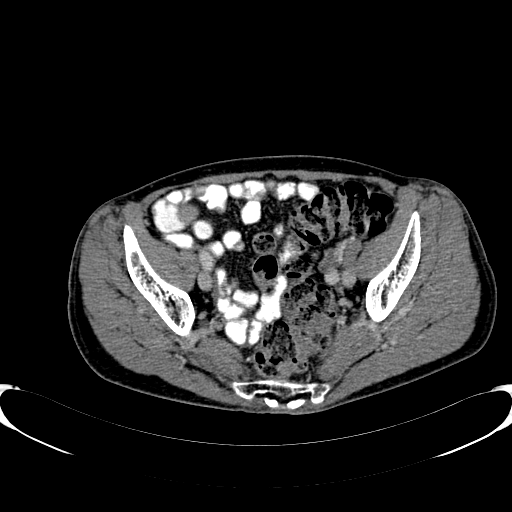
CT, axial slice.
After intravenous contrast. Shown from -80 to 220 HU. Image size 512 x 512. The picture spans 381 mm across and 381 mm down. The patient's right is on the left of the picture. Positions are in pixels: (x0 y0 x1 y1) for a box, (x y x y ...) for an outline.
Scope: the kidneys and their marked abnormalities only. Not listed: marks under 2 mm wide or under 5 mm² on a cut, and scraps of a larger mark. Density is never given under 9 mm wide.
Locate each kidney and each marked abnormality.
This slice is about 8 cm below the level of the kidneys and shows no kidney.